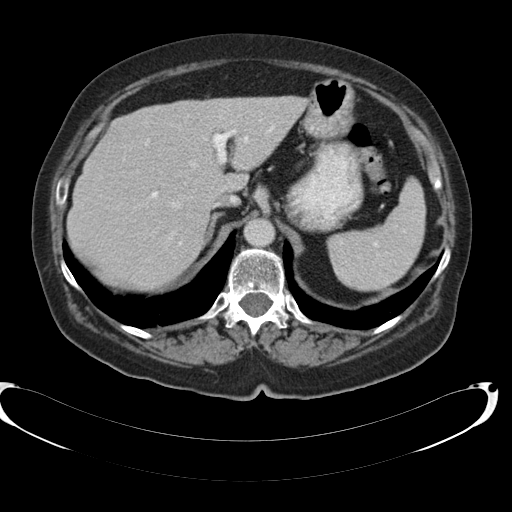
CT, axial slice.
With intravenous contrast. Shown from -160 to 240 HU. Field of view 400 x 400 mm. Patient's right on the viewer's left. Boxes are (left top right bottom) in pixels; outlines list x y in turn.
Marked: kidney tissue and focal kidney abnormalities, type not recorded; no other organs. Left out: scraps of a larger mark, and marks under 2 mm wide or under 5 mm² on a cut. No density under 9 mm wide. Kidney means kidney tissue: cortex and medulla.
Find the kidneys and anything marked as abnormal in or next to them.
The slice lies above the level of the kidneys, by less than 3 cm; no kidney tissue is cut.